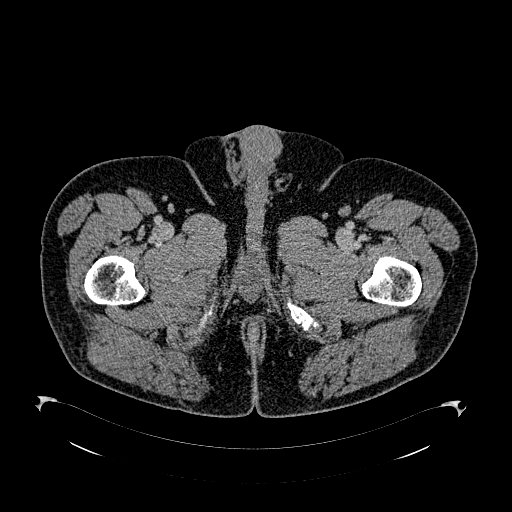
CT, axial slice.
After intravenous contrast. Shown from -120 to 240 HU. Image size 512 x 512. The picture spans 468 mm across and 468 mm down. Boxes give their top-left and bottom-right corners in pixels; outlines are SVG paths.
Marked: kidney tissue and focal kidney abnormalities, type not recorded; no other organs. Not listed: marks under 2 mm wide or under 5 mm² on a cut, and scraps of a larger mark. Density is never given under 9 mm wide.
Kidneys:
This slice is roughly 28 cm below the level of the kidneys and shows no kidney.